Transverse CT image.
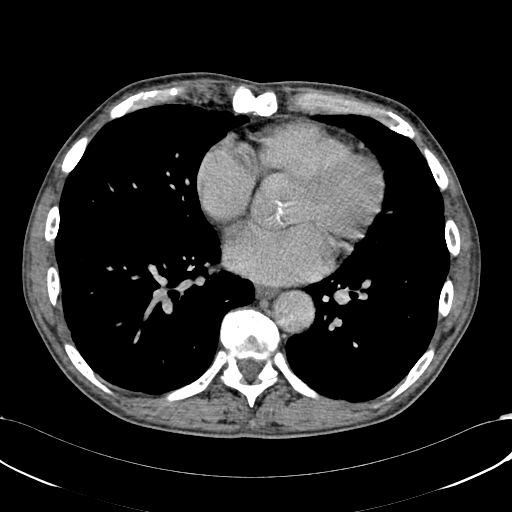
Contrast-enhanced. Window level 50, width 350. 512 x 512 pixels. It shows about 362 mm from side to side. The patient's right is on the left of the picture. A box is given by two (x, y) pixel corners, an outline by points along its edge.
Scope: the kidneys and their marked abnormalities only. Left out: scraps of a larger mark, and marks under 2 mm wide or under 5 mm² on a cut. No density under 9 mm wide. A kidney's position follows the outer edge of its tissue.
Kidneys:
No kidney is on this slice, which lies about 9 cm above the level of the kidneys.